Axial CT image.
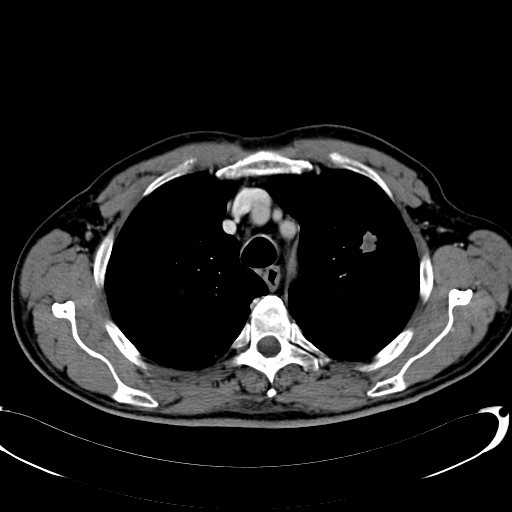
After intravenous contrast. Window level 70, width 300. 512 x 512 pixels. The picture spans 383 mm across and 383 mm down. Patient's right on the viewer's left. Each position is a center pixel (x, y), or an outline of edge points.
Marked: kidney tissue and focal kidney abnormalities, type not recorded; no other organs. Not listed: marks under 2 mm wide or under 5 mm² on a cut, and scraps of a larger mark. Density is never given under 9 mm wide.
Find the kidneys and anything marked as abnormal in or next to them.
This slice is roughly 24 cm above the level of the kidneys and shows no kidney.